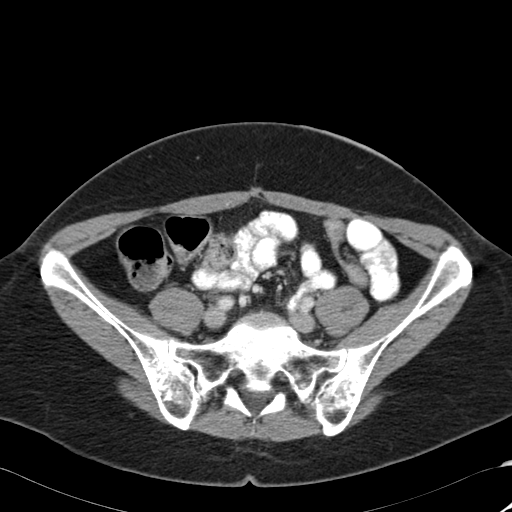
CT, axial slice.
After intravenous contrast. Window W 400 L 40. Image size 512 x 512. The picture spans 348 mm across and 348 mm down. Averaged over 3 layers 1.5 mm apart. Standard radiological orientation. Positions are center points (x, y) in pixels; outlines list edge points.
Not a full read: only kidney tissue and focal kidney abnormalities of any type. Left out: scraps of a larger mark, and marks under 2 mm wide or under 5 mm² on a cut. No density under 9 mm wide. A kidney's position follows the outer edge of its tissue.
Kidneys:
This slice is about 3 cm below the level of the kidneys and shows no kidney.